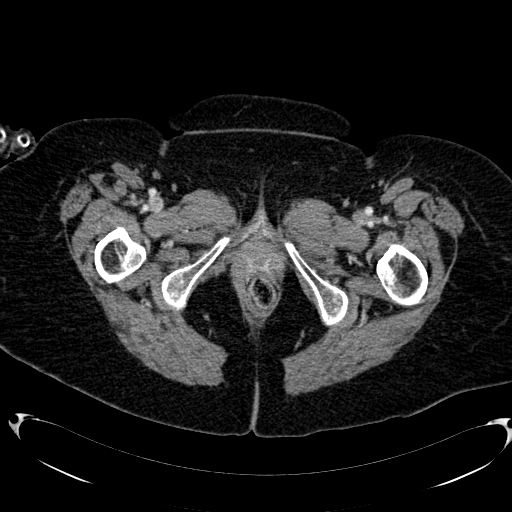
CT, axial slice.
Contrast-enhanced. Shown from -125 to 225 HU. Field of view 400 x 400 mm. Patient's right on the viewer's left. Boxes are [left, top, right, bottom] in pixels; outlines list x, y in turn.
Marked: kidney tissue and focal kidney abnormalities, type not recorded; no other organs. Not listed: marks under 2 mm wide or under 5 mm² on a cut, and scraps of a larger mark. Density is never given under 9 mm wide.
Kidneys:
This slice is roughly 18 cm below the level of the kidneys and shows no kidney.